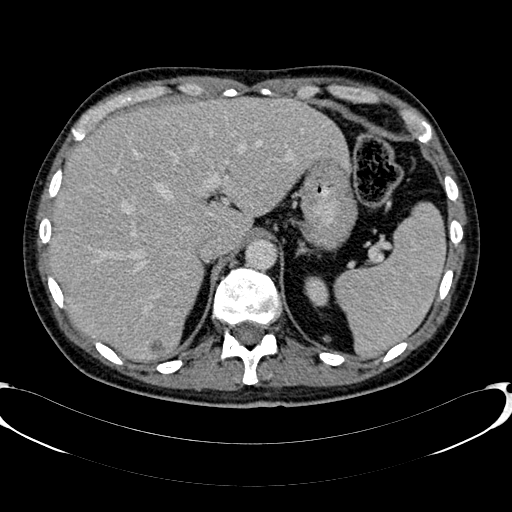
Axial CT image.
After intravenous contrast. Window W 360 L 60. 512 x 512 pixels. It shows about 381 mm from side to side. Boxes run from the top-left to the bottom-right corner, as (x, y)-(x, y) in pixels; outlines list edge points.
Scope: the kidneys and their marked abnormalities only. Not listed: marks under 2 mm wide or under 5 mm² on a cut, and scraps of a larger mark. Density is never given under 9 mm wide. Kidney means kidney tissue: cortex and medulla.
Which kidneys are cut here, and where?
The right kidney is not seen on this cut. Left kidney tissue: (303, 275)-(330, 308), cut through its upper pole.
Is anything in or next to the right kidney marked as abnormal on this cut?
No.
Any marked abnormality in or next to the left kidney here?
No. The left kidney shows no marked abnormality here.